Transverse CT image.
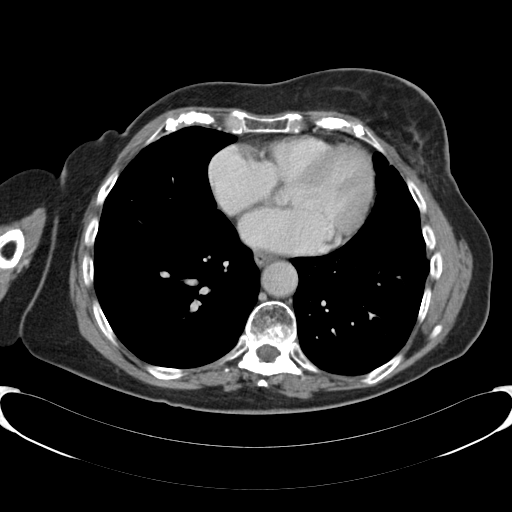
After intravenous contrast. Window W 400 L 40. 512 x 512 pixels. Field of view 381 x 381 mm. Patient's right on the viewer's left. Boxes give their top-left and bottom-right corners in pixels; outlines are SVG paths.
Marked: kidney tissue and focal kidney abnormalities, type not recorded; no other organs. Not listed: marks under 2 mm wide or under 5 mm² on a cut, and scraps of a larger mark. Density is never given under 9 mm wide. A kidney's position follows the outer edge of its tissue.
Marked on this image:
This slice is about 5 cm above the level of the kidneys and shows no kidney.